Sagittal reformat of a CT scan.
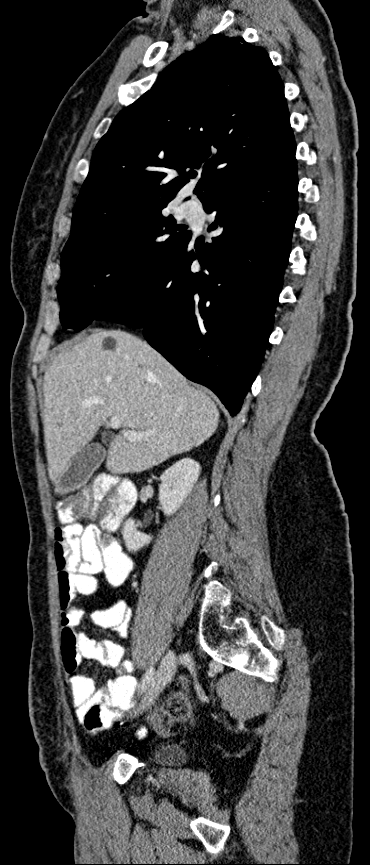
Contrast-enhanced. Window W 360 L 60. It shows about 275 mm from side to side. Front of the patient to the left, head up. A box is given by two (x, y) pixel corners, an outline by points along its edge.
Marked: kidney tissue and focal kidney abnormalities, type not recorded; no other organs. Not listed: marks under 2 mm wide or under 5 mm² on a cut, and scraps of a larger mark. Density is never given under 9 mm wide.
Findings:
Right kidney tissue: in two parts, outline (128, 518) (133, 518) (134, 527) (138, 532) (141, 534) (145, 534) (149, 536) (149, 541) (147, 543) (141, 545) (137, 548) (128, 547) (127, 544) (127, 537) (128, 536) (122, 530) (126, 526) (125, 522) and outline (183, 458) (192, 459) (198, 463) (197, 478) (177, 509) (172, 513) (166, 513) (163, 510) (159, 499) (161, 476) (170, 466) (172, 466).
No focal abnormality is marked in the right kidney on this image.